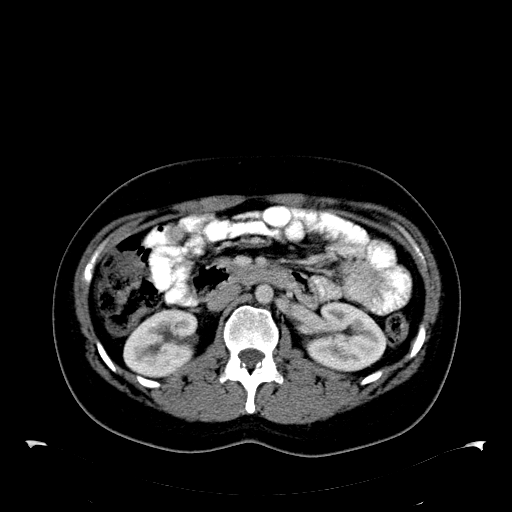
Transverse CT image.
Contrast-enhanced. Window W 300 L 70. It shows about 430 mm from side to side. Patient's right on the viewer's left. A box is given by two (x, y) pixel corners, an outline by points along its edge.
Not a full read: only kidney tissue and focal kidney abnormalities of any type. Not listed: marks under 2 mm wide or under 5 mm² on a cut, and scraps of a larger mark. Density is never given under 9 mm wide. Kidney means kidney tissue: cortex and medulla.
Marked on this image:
Right kidney tissue: outline (169, 310) (177, 310) (191, 314) (196, 320) (195, 332) (185, 341) (191, 344) (194, 351) (193, 356) (185, 366) (167, 376) (146, 376) (139, 373) (136, 369) (129, 366) (125, 362) (123, 358) (124, 346) (132, 332) (145, 320) (154, 316) (158, 312). Left kidney tissue: outline (333, 302) (339, 302) (340, 304) (346, 304) (358, 308) (359, 310) (368, 314) (380, 327) (383, 334) (386, 337) (387, 344) (386, 349) (383, 352) (383, 355) (379, 361) (361, 370) (341, 371) (325, 367) (322, 364) (319, 364) (314, 361) (308, 355) (306, 348) (307, 341) (313, 341) (314, 339) (324, 337) (343, 336) (344, 338) (350, 336) (352, 334) (352, 332) (349, 327) (347, 327) (344, 330) (336, 328) (332, 325) (329, 320) (323, 319) (321, 317) (321, 308) (325, 305) (332, 304); the slice crosses its interpolar region.
No focal abnormality is marked in either kidney on this image.